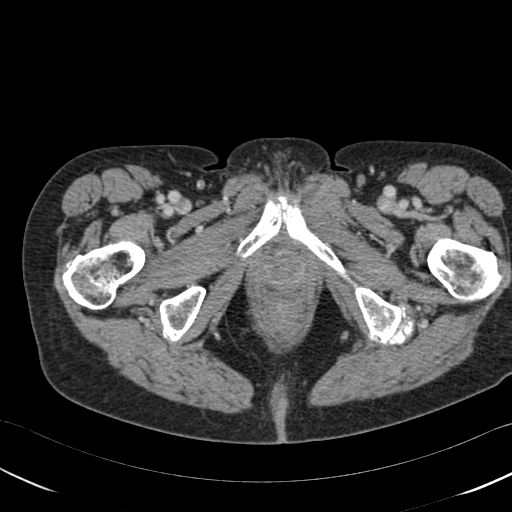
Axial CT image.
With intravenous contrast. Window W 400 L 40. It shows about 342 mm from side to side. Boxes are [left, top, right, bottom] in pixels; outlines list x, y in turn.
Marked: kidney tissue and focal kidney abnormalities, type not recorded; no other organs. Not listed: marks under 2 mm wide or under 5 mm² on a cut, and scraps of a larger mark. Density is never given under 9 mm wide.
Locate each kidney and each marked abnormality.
This slice is about 17 cm below the level of the kidneys and shows no kidney.